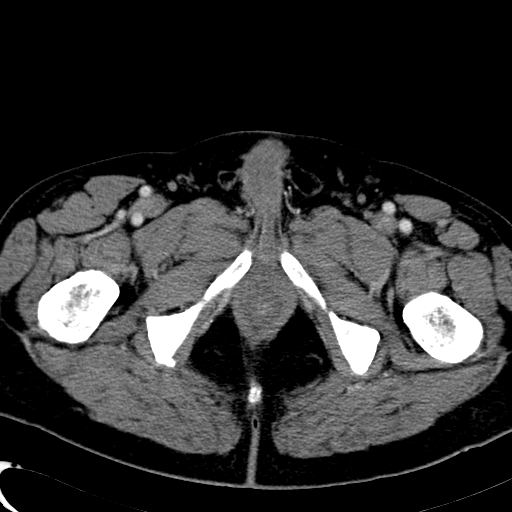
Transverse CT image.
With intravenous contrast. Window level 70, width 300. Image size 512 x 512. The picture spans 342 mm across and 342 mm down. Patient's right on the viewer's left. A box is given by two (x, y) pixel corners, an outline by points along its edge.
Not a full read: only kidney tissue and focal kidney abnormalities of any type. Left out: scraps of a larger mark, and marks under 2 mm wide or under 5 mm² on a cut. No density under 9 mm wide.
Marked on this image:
This slice is about 19 cm below the level of the kidneys and shows no kidney.